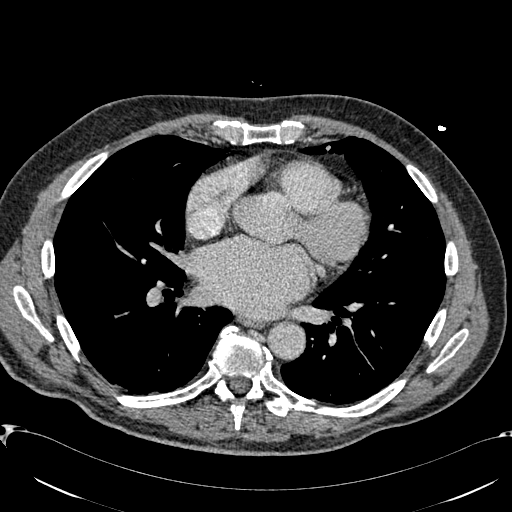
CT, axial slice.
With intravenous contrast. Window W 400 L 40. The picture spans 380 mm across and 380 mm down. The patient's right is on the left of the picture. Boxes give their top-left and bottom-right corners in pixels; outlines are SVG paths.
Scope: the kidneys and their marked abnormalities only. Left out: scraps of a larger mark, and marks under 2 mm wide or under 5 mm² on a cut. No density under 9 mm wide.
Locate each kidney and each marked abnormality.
No kidney is on this slice, which lies roughly 13 cm above the level of the kidney.